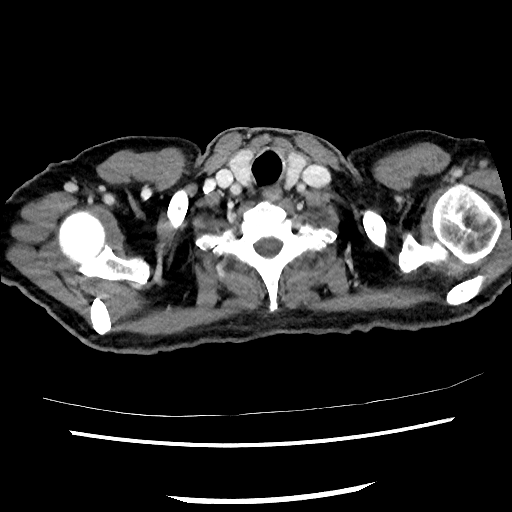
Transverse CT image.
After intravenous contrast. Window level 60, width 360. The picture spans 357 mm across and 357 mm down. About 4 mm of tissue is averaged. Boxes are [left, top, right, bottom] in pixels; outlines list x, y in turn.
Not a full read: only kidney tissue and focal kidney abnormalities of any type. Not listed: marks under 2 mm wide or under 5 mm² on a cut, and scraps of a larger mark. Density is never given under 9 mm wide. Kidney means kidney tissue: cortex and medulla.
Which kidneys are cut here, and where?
The slice lies above the level of the kidneys, by roughly 26 cm; no kidney tissue is cut.
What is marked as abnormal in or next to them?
None.